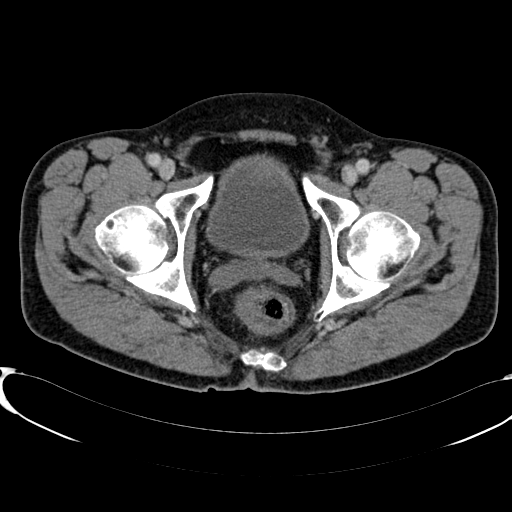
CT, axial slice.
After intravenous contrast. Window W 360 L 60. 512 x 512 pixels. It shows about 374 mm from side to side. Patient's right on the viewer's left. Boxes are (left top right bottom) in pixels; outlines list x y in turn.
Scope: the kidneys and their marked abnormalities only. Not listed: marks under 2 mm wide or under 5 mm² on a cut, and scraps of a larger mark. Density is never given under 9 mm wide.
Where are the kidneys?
No kidney is on this slice, which lies roughly 19 cm below the level of the kidneys.
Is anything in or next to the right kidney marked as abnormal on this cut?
No.
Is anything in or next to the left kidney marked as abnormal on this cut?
No.